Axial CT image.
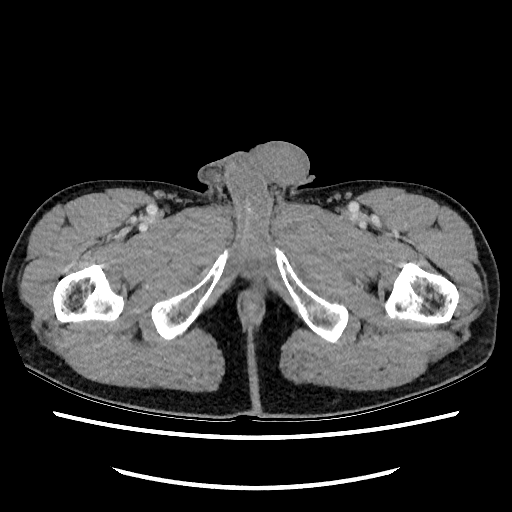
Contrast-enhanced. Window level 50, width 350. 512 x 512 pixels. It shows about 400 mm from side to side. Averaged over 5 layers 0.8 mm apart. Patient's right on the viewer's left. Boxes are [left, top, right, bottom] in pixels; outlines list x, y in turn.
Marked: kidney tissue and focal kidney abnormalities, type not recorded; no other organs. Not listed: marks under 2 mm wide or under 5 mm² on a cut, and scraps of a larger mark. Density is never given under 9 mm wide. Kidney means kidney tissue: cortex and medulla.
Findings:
This slice is roughly 25 cm below the level of the kidneys and shows no kidney.